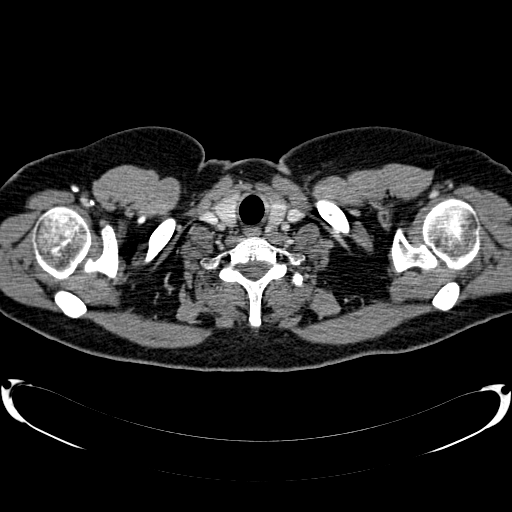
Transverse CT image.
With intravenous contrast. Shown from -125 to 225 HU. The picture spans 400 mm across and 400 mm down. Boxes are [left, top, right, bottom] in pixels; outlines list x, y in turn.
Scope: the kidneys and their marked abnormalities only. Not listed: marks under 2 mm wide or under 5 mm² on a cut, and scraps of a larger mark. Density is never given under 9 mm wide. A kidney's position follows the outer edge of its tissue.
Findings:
No kidney is on this slice, which lies roughly 30 cm above the level of the kidneys.